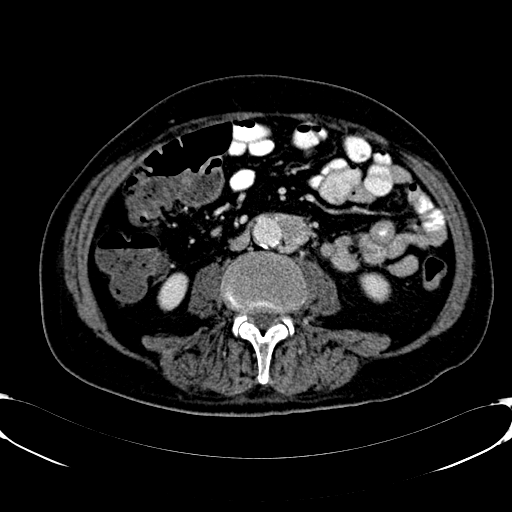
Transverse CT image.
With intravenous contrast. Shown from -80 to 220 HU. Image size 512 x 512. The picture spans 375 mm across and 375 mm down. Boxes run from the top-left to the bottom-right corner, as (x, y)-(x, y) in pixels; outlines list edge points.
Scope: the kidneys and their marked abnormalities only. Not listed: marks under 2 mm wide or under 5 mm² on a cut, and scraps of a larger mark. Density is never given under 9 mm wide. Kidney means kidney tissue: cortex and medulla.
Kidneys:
The right renal parenchyma is at (157, 272)-(190, 312), cut through its lower third. The left renal parenchyma is at (359, 271)-(391, 303), cut through its lower third.
No focal abnormality is marked in either kidney on this image.